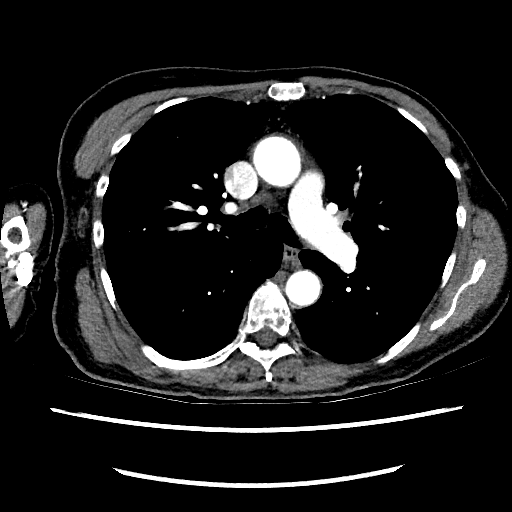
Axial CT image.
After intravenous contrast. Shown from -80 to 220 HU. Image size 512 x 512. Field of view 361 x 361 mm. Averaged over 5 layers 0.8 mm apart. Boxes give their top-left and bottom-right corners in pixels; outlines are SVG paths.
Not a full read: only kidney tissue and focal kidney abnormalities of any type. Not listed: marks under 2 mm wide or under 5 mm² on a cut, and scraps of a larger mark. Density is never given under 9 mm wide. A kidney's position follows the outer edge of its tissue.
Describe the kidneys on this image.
No kidney is on this slice, which lies about 12 cm above the level of the kidneys.